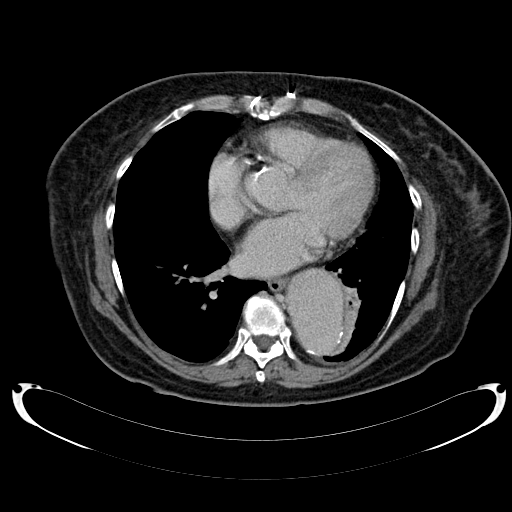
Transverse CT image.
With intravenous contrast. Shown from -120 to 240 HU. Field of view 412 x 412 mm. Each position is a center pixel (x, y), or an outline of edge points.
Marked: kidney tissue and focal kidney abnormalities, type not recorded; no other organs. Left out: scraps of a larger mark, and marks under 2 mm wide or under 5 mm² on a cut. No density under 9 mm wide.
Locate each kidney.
This slice is about 10 cm above the level of the kidneys and shows no kidney.
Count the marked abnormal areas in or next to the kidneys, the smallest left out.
None.